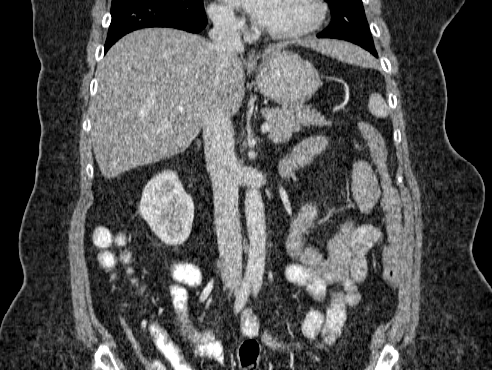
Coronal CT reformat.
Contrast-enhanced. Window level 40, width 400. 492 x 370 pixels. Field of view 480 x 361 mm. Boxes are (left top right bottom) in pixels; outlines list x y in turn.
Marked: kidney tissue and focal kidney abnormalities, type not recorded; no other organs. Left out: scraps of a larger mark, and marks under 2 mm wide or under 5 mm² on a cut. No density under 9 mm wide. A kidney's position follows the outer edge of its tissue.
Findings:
Right kidney (138 169 196 248). The left kidney is not seen on this cut.
No focal abnormality is recorded in the right kidney on this cut.